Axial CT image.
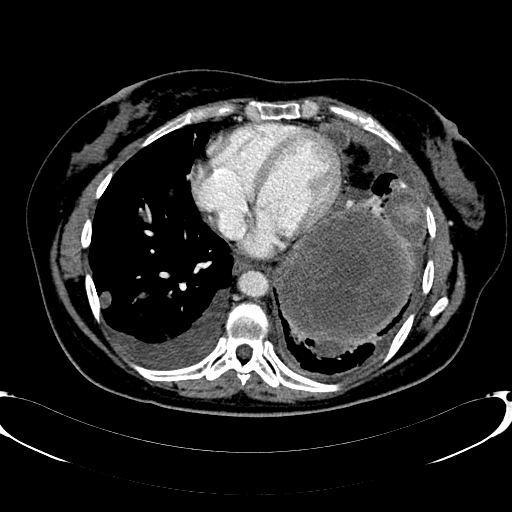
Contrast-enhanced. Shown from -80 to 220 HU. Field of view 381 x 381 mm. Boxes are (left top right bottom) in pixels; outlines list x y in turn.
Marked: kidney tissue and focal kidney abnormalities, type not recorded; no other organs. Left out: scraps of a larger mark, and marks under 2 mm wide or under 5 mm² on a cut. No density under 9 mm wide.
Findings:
No kidney is on this slice, which lies roughly 7 cm above the level of the kidneys.